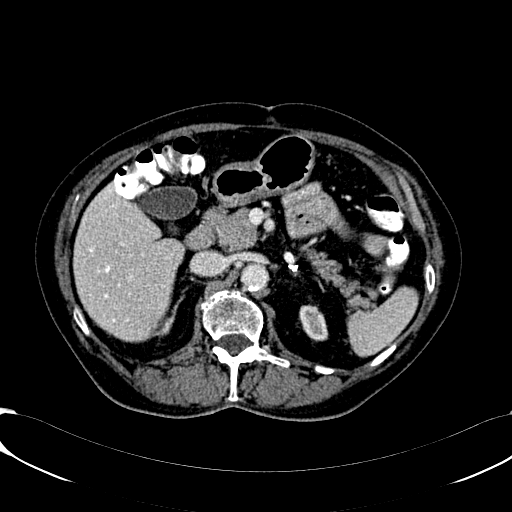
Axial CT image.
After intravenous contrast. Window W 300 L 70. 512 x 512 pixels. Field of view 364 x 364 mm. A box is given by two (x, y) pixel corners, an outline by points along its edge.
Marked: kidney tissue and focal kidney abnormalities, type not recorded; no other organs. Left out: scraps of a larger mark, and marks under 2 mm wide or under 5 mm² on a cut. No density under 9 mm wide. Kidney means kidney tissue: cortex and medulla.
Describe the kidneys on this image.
Right kidney tissue: (159, 316)-(176, 338). Left kidney (297, 305)-(330, 342), at the level of its upper third.
No lesion is recorded in either kidney on this cut.